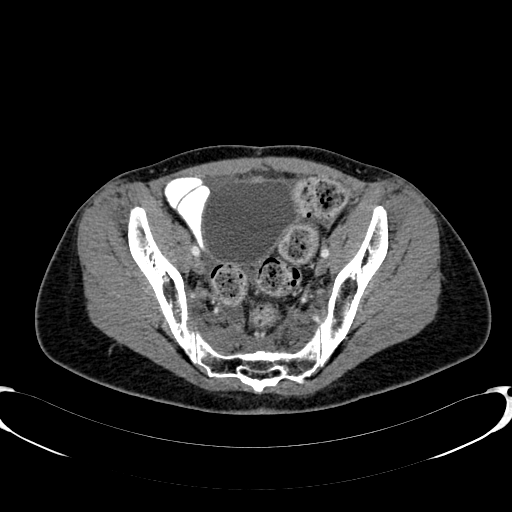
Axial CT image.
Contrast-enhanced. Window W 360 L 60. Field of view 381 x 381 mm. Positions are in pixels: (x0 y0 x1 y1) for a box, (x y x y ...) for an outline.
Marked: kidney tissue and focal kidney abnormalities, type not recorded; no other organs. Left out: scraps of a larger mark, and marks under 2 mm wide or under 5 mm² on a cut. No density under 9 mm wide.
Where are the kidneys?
No kidney is on this slice, which lies about 10 cm below the level of the kidneys.
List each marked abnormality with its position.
None.